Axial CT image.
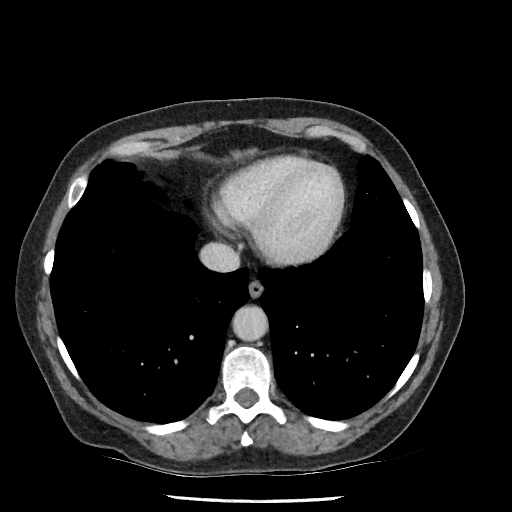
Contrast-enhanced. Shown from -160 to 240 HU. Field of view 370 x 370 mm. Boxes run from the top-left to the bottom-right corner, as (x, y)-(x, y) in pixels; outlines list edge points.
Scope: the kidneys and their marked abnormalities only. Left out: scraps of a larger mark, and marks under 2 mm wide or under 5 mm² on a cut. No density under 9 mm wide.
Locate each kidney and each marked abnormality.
The slice lies above the level of the kidneys, by about 6 cm; no kidney tissue is cut.